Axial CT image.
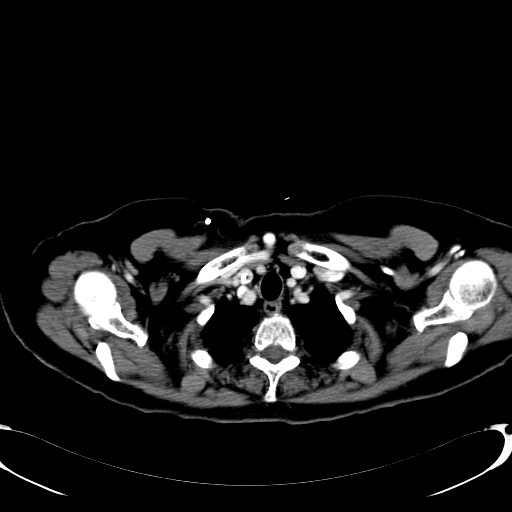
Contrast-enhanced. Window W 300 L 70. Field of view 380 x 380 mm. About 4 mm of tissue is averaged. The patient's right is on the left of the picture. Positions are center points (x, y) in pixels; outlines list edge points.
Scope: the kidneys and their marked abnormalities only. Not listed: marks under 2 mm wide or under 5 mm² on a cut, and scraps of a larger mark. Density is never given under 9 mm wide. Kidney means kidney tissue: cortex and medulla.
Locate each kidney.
This slice is about 24 cm above the level of the kidneys and shows no kidney.
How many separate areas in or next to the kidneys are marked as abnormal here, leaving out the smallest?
None.